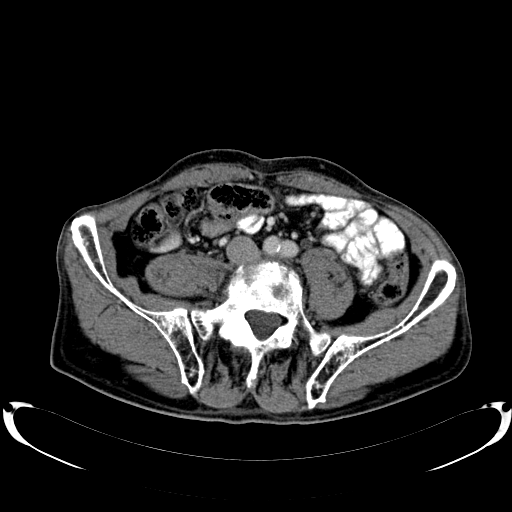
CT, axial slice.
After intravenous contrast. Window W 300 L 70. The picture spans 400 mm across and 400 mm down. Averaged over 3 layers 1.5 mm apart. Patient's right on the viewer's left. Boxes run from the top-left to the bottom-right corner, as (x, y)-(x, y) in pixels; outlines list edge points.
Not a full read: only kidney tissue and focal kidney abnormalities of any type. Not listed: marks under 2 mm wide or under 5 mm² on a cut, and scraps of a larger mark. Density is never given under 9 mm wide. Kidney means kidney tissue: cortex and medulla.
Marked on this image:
The slice lies below the level of the kidneys, by about 3 cm; no kidney tissue is cut.